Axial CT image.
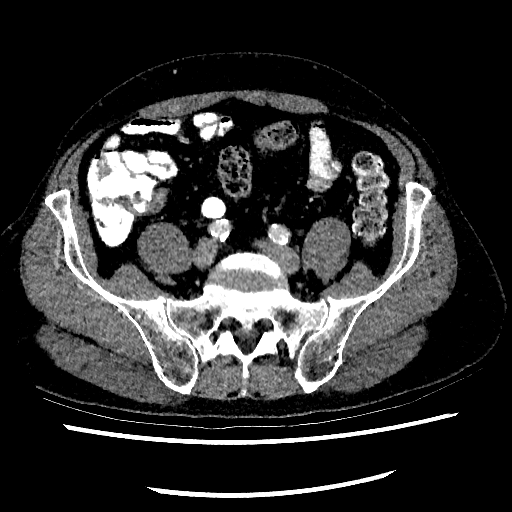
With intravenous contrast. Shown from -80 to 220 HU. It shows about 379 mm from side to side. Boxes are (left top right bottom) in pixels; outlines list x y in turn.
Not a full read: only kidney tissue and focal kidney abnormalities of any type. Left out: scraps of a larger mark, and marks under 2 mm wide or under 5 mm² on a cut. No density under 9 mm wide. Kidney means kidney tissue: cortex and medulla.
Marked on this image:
No kidney is on this slice, which lies roughly 9 cm below the level of the kidneys.